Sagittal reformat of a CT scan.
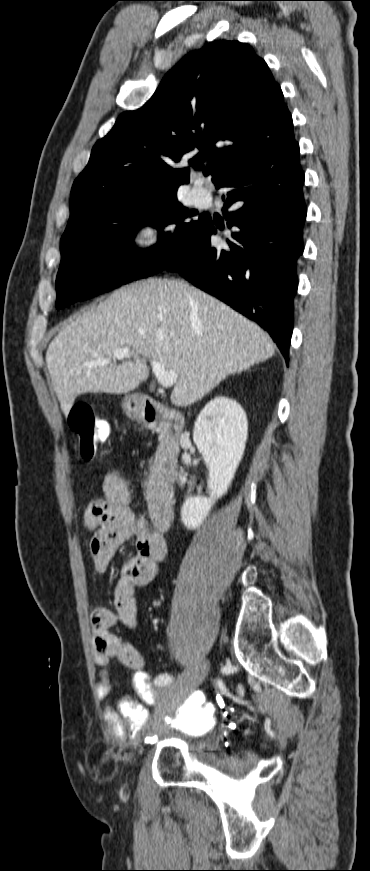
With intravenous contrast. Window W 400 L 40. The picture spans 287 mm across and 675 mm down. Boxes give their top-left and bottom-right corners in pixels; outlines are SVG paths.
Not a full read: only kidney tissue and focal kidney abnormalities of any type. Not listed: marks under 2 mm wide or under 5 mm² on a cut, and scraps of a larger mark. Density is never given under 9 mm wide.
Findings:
The right renal parenchyma is at x1=180 y1=395 x2=249 y2=530.
The right kidney shows no marked lesion here.